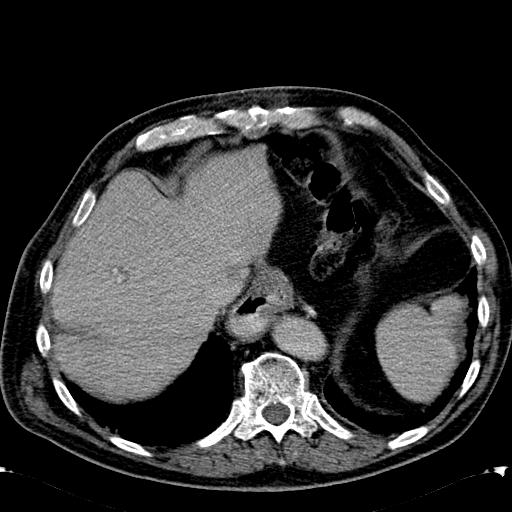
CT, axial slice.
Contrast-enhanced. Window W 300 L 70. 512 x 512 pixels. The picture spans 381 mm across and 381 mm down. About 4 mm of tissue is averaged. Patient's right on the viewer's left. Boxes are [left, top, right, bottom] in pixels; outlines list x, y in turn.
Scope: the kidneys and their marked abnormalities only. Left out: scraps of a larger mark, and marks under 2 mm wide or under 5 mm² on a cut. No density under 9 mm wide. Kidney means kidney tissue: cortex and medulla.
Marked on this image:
This slice is about 3 cm above the level of the kidneys and shows no kidney.